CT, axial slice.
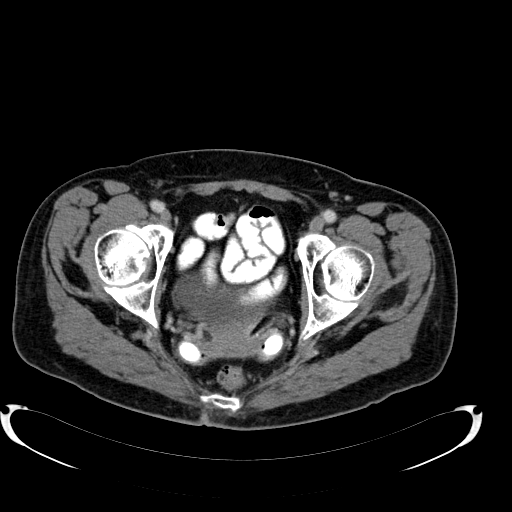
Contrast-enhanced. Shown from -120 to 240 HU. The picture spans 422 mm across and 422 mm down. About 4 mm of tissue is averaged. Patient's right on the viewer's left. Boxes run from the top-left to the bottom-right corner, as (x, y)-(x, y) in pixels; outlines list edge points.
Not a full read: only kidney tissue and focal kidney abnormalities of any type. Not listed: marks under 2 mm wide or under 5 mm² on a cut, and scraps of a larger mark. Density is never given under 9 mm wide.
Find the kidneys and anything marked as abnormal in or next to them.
The slice lies below the level of the kidneys, by roughly 17 cm; no kidney tissue is cut.